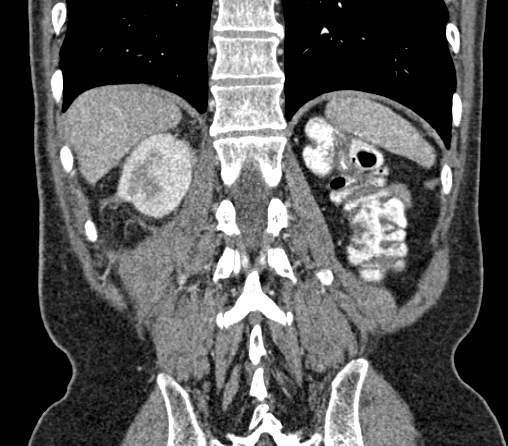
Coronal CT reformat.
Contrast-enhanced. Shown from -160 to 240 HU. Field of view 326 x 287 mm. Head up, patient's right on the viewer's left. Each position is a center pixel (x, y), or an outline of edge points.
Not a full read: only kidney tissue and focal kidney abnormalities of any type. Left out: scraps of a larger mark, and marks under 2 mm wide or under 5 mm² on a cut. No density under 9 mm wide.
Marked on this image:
Right kidney tissue: outline (161, 132) (169, 132) (170, 136) (183, 140) (193, 151) (190, 160) (192, 179) (191, 184) (188, 188) (179, 196) (177, 208) (166, 215) (154, 216) (139, 210) (131, 203) (125, 202) (117, 198) (117, 194) (122, 170) (133, 151) (145, 140). The left kidney is not seen on this cut.
No focal lesion is recorded in the right kidney on this cut.